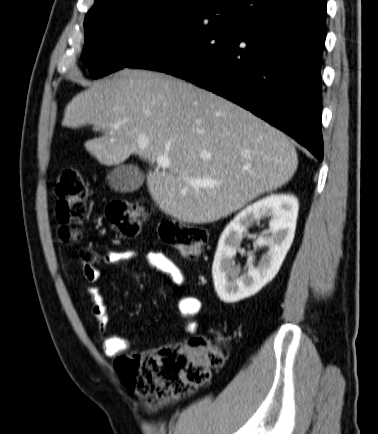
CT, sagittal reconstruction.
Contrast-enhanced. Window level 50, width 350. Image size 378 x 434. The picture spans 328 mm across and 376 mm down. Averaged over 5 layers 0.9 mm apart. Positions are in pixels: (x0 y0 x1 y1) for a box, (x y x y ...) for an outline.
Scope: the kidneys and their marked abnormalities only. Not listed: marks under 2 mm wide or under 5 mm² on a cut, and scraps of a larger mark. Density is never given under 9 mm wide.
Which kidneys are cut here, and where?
Right kidney (210 191 301 305).
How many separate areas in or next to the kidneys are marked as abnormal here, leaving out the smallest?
None.
No focal abnormality is marked in the right kidney on this image.